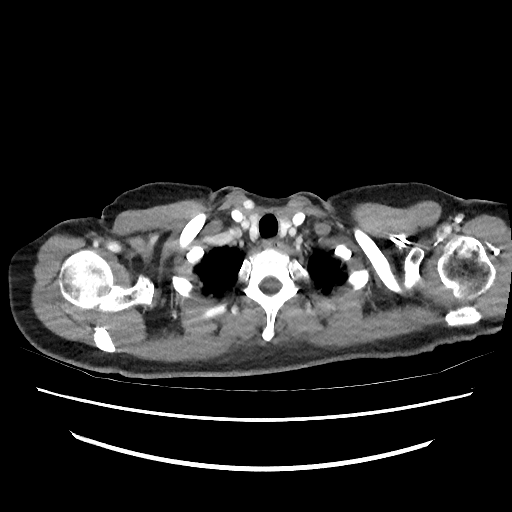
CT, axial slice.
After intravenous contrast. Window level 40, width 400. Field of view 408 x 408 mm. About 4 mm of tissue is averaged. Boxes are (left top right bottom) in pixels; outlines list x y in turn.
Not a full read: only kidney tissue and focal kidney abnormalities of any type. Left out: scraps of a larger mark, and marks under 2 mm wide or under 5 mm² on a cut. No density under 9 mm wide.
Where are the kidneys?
This slice is about 26 cm above the level of the kidneys and shows no kidney.
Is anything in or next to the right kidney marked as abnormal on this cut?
No.
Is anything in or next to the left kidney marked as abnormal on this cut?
No.